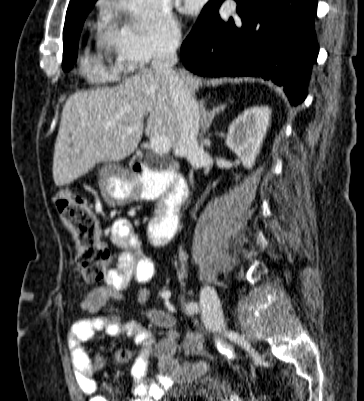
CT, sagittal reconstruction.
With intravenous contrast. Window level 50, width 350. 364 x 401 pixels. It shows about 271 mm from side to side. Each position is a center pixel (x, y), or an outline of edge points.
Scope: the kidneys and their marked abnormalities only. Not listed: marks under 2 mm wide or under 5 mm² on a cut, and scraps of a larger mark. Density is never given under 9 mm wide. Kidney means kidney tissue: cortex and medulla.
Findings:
Right kidney tissue: outline (252, 107) (271, 107) (271, 126) (265, 132) (265, 139) (261, 145) (260, 153) (257, 156) (255, 163) (252, 167) (246, 167) (238, 159) (237, 156) (234, 153) (232, 153) (225, 138) (228, 135) (228, 128) (232, 121) (236, 119) (245, 109) (250, 109).
The right kidney shows no marked lesion here.